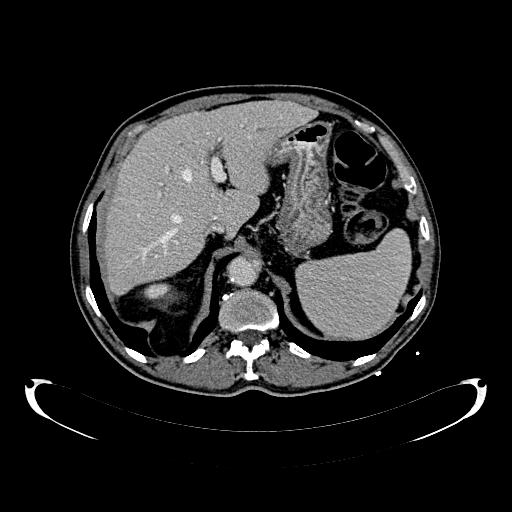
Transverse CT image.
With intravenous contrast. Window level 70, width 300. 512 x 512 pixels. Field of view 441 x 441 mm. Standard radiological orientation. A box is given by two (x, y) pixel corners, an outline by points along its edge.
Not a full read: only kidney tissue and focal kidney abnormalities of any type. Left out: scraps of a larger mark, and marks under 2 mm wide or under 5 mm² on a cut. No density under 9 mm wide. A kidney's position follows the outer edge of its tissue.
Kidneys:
Right kidney tissue: (141, 280)-(181, 312). No left kidney on this image.
Abnormality of the right kidney, at (135, 289)-(145, 301); only its edge is cut here.